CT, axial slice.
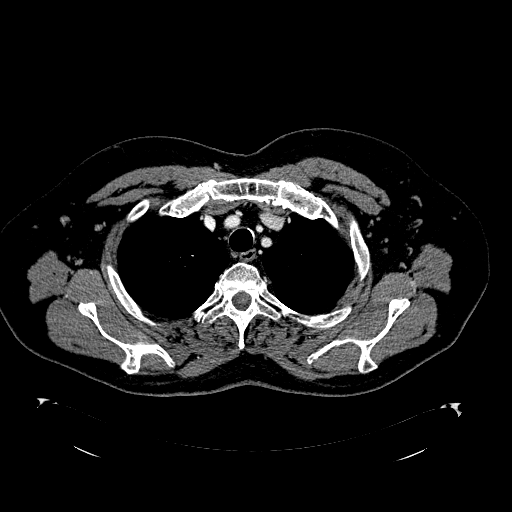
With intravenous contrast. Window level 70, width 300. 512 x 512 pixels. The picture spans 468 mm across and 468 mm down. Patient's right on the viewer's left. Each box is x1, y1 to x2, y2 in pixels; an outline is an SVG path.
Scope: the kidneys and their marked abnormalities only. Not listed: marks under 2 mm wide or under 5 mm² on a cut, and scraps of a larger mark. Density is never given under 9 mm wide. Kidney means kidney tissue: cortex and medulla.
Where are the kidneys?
The slice lies above the level of the kidneys, by about 23 cm; no kidney tissue is cut.
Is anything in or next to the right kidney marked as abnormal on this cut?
No.
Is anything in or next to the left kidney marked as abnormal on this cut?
No.